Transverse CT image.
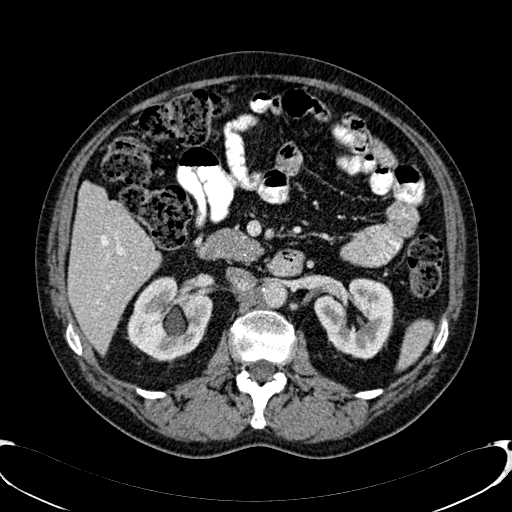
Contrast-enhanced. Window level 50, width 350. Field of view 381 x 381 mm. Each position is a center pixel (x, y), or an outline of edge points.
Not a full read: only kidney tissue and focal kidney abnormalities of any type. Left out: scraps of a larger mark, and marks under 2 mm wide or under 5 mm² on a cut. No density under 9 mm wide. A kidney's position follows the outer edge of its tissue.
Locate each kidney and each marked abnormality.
Right kidney tissue: outline (165, 277) (173, 278) (176, 282) (177, 289) (175, 298) (172, 302) (165, 306) (163, 311) (163, 317) (161, 318) (161, 323) (163, 324) (164, 330) (169, 335) (178, 335) (179, 333) (187, 330) (189, 322) (183, 306) (183, 298) (185, 296) (187, 296) (188, 294) (199, 293) (210, 298) (212, 302) (211, 320) (208, 322) (206, 332) (204, 333) (200, 343) (192, 351) (172, 360) (160, 360) (154, 356) (146, 355) (143, 351) (141, 351) (135, 345) (133, 345) (129, 339) (128, 331) (130, 317) (132, 316) (134, 311) (134, 304) (136, 303) (137, 298) (140, 296) (142, 290) (146, 286) (150, 285) (153, 281). Left kidney tissue: outline (357, 278) (361, 278) (362, 280) (380, 282) (381, 284) (386, 286) (391, 292) (392, 303) (394, 304) (394, 314) (392, 315) (392, 327) (390, 335) (388, 336) (388, 339) (382, 349) (376, 355) (369, 357) (368, 359) (363, 359) (362, 357) (356, 357) (351, 355) (350, 353) (341, 352) (339, 349) (337, 349) (335, 345) (329, 340) (328, 334) (325, 331) (323, 325) (318, 320) (314, 309) (314, 304) (316, 303) (318, 298) (331, 296) (334, 300) (340, 302) (345, 309) (345, 319) (347, 320) (348, 327) (355, 328) (356, 331) (360, 331) (367, 323) (367, 318) (361, 312) (359, 307) (355, 305) (355, 303) (353, 302) (352, 295) (349, 292) (349, 284) (353, 280) (356, 280).
No focal lesion is recorded in either kidney on this cut.